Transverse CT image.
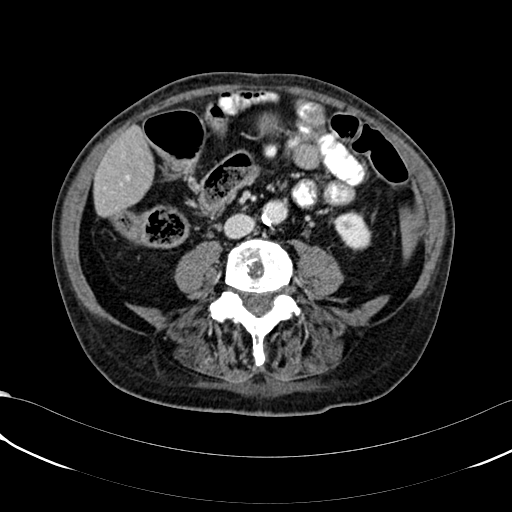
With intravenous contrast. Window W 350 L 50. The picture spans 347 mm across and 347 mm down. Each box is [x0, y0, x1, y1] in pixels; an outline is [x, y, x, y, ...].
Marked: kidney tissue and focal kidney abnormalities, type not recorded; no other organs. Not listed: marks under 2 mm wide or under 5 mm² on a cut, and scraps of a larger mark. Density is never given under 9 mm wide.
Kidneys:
The right kidney is not seen on this cut. Left kidney tissue: [333, 210, 374, 251].
No focal abnormality is marked in the left kidney on this image.